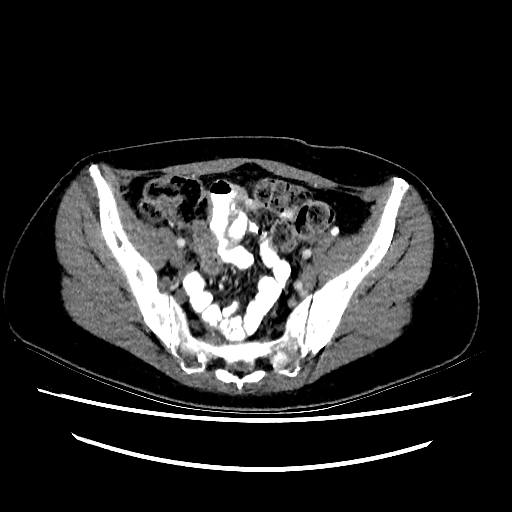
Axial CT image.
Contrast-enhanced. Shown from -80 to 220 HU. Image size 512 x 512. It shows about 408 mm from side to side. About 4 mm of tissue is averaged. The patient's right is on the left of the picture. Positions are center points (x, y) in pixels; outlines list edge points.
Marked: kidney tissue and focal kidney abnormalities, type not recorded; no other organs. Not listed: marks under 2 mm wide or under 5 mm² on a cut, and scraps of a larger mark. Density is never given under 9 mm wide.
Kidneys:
The slice lies below the level of the kidneys, by roughly 12 cm; no kidney tissue is cut.